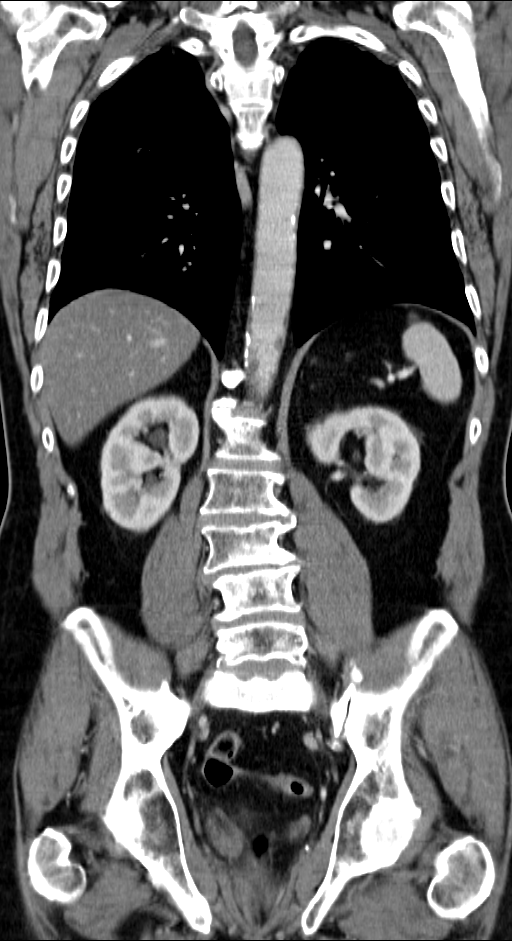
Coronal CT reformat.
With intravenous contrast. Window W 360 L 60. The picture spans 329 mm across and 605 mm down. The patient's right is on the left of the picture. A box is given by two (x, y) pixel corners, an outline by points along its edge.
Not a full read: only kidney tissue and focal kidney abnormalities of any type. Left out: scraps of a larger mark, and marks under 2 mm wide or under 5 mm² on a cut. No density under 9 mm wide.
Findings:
The right renal parenchyma is at (99, 395)-(201, 532). Left kidney (307, 406)-(422, 525).
No focal abnormality is marked in the left kidney on this image.